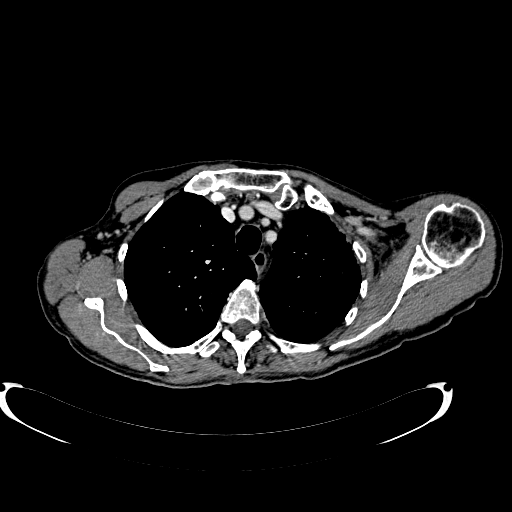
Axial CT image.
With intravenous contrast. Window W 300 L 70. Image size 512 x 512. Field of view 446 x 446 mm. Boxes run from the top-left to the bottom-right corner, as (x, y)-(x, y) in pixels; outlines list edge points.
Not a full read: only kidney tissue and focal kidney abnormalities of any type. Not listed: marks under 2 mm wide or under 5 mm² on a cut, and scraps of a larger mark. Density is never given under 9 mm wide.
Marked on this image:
No kidney is on this slice, which lies roughly 24 cm above the level of the kidneys.